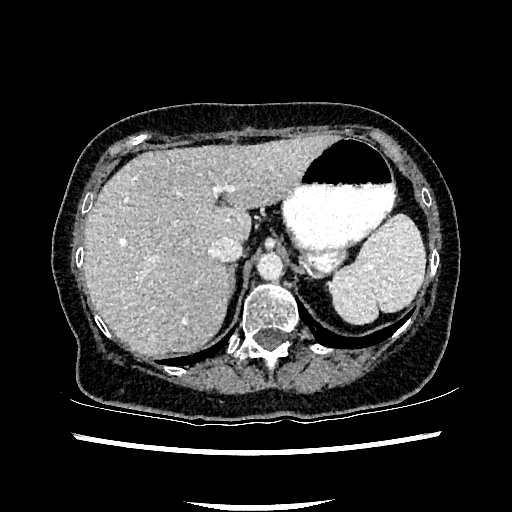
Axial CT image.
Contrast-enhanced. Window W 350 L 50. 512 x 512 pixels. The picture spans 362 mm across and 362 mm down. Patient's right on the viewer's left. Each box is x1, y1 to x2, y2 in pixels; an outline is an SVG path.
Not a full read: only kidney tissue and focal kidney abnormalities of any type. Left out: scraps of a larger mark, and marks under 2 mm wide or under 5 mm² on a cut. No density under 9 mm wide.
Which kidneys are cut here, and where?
No kidney is on this slice, which lies less than 3 cm above the level of the kidneys.
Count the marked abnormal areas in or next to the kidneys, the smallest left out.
None.